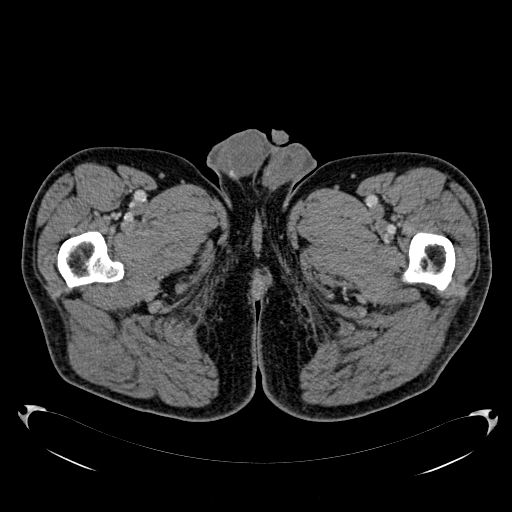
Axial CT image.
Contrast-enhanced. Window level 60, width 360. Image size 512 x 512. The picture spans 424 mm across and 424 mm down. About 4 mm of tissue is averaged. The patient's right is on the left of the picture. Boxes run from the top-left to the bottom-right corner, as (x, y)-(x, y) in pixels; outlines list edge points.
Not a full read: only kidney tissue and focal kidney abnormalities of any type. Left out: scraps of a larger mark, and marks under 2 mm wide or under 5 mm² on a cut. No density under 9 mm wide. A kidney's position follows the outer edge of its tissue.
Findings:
This slice is roughly 27 cm below the level of the kidney and shows no kidney.